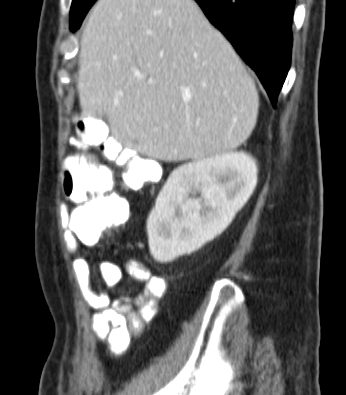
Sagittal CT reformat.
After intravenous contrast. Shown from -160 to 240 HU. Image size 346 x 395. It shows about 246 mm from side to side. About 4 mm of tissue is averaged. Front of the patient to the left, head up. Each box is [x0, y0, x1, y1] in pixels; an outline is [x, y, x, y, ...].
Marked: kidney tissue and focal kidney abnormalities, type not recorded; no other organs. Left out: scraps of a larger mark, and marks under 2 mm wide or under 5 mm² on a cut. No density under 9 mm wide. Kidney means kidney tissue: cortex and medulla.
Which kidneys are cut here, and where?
Right kidney tissue: [145, 150, 260, 264].
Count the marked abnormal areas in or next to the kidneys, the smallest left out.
None.
No focal abnormality is marked in the right kidney on this image.